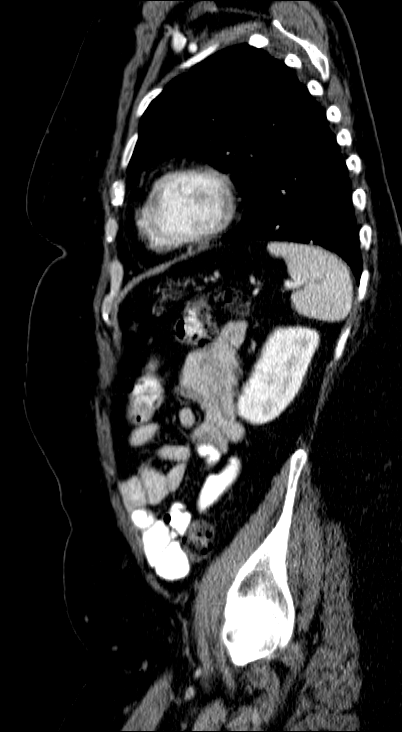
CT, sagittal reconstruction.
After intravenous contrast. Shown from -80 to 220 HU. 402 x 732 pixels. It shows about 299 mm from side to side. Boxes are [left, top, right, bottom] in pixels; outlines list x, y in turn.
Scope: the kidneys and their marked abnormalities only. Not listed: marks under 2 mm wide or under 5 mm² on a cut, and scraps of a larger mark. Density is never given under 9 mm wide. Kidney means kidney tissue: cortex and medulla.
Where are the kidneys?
Left kidney tissue: outline [294, 327, 312, 329, 319, 335, 320, 338, 319, 345, 309, 366, 302, 386, 292, 402, 275, 419, 265, 424, 251, 424, 241, 418, 239, 415, 237, 407, 238, 399, 259, 360, 262, 350, 269, 337, 278, 329].
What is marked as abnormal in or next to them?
The left kidney shows no marked focal lesion here.